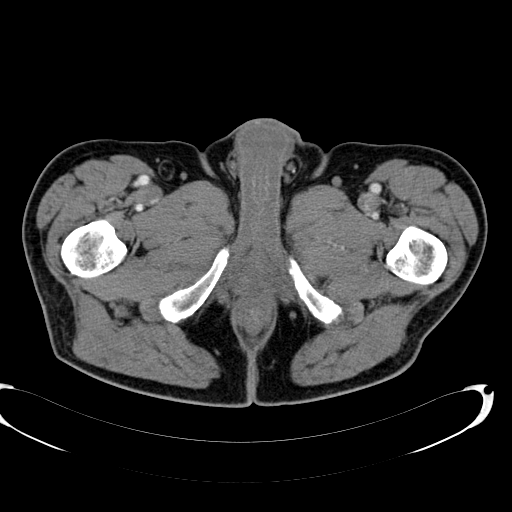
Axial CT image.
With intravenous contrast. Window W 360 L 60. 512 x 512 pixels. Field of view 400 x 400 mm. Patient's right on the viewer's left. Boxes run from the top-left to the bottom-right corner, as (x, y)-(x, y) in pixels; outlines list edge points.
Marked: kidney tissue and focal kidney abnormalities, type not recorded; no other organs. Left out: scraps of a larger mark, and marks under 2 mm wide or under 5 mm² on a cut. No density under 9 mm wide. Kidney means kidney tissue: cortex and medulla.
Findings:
No kidney is on this slice, which lies roughly 23 cm below the level of the kidney.